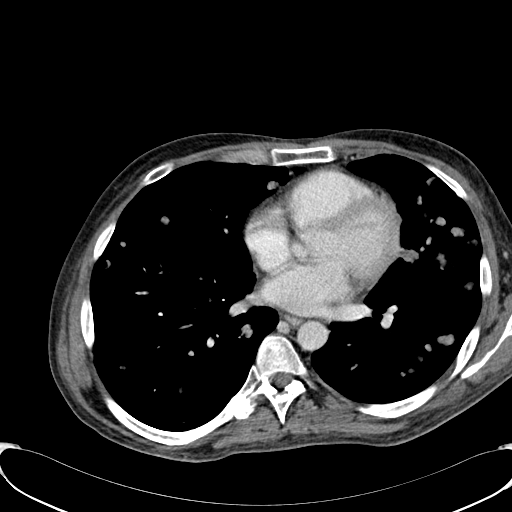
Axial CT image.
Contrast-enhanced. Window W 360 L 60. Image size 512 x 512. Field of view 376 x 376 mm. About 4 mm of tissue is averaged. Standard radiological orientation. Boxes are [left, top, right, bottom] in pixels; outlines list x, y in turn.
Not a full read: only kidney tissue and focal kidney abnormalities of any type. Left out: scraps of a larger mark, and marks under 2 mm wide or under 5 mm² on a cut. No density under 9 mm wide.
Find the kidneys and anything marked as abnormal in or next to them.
This slice is about 12 cm above the level of the kidneys and shows no kidney.